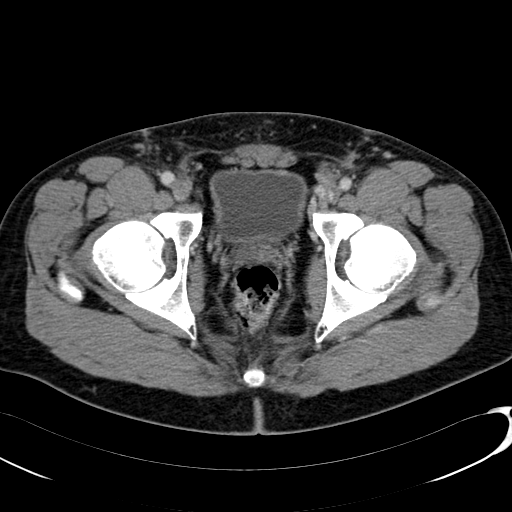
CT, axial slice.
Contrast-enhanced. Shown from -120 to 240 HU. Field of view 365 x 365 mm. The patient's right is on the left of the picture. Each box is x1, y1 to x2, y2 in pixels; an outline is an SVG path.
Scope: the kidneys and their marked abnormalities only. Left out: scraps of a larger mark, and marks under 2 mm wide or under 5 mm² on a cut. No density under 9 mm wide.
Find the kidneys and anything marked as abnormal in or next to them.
This slice is about 19 cm below the level of the kidneys and shows no kidney.